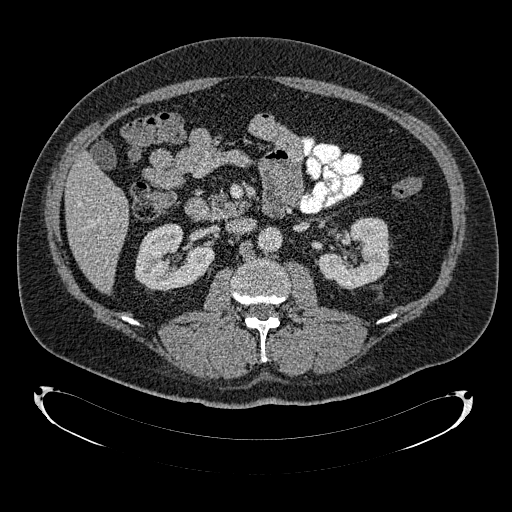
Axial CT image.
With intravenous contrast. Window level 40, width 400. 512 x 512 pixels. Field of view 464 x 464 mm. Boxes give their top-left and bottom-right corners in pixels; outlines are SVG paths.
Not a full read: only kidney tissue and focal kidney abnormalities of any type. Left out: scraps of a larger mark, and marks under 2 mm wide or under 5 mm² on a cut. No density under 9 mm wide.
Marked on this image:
Right kidney tissue: outline M168 224H175L181 228L182 244L177 251H170L164 255L162 259L165 263L173 268H179L185 262L187 252L196 247H209L213 251L214 259L207 268L205 273L196 282L182 288L153 290L143 285L138 280L135 273L136 261L144 238L151 231L160 226Z, cut through its middle third. Left kidney tissue: outline M371 217L382 219L389 230V263L387 269L376 282H371L352 290L338 285L334 280L330 281L327 279L319 267L320 258L326 254L333 253L339 255L341 258V262L351 269L358 267L364 261L361 252L362 243L360 241H354L352 239L350 227L355 221Z.
| Finding | Site and notes | Size | Density | Location |
|---|---|---|---|---|
| lesion, left kidney | only its edge is cut here | - | - | x1=377 y1=292 x2=385 y2=301 |
The right kidney shows no marked lesion here.